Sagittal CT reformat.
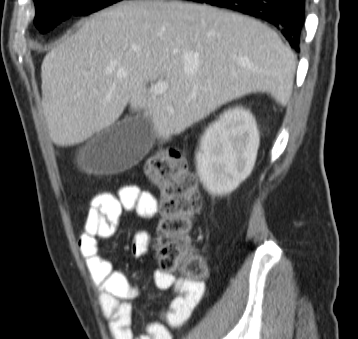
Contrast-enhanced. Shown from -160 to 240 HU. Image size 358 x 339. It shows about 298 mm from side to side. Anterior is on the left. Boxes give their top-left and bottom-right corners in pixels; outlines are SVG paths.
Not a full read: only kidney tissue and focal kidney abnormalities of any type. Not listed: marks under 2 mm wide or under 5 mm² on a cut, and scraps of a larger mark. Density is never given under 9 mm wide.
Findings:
Right kidney tissue: outline M236 107H244L249 110L257 124L260 137L257 149V156L251 175L228 194L216 195L205 186L196 168L200 138L211 123L224 112Z.
The right kidney shows no marked abnormality here.